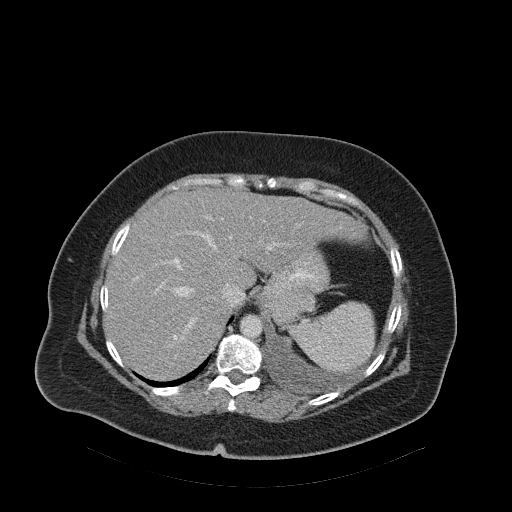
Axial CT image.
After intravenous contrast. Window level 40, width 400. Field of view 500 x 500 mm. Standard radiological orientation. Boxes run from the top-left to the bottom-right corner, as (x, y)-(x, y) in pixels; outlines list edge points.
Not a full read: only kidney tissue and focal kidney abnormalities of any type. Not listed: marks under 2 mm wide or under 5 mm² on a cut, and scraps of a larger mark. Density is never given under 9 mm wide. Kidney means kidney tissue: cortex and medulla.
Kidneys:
No kidney is on this slice, which lies roughly 4 cm above the level of the kidneys.